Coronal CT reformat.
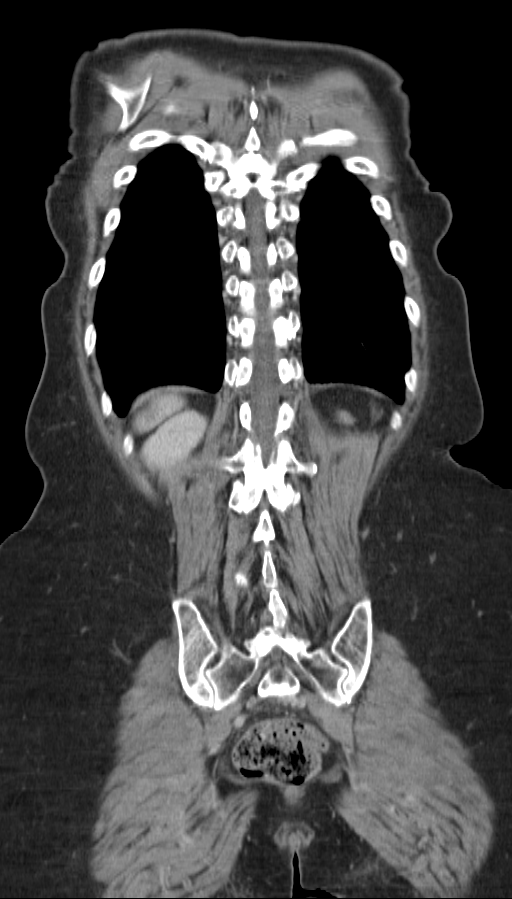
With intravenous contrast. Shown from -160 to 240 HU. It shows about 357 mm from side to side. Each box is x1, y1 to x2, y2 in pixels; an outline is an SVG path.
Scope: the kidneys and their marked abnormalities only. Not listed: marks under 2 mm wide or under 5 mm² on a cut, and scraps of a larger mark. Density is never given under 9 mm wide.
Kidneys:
Right kidney tissue: outline M187 411H196L205 418L207 421V426L204 435L184 461H180L166 470L156 469L150 463L147 462L144 457V446L146 441L158 428L168 420L180 413H184Z. The left renal parenchyma is at x1=339 y1=411 x2=352 y2=425.
No focal abnormality is recorded in either kidney on this cut.